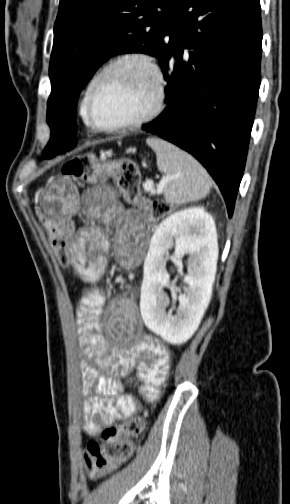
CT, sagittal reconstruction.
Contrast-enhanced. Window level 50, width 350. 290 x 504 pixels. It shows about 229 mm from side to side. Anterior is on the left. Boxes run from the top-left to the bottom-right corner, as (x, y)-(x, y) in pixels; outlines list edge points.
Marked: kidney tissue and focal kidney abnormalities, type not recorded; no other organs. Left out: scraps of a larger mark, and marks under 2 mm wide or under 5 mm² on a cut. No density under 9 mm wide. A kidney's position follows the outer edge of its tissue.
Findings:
Left kidney (139, 207)-(220, 347).
The left kidney shows no marked focal abnormality here.